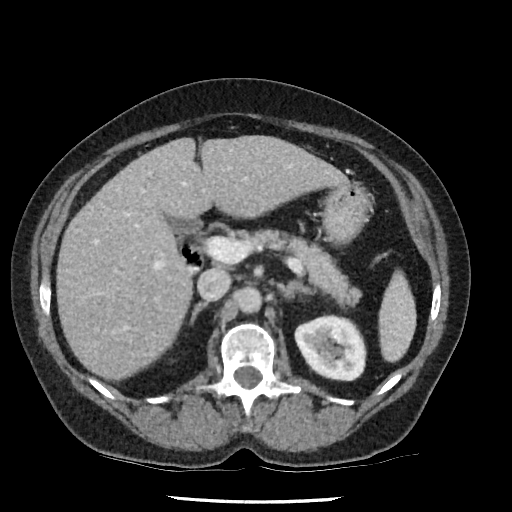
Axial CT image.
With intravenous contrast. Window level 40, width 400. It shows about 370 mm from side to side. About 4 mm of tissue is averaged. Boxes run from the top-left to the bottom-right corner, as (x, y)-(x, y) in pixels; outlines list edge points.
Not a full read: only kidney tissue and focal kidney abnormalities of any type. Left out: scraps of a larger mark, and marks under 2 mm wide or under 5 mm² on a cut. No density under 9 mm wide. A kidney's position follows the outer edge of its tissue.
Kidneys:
The right kidney ends at about this level. Left kidney tissue: (293, 314)-(367, 383); the slice crosses its upper pole.
No focal abnormality is recorded in the left kidney on this cut.